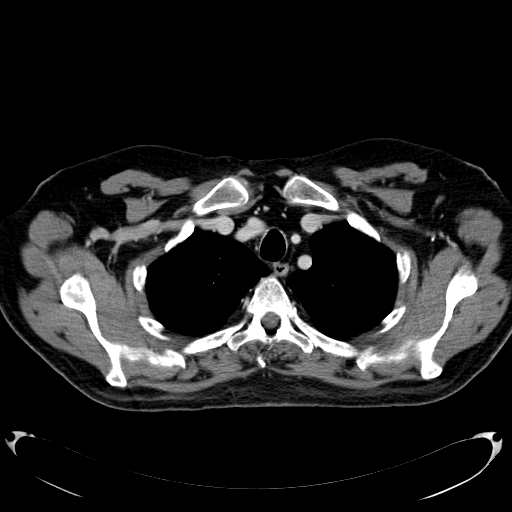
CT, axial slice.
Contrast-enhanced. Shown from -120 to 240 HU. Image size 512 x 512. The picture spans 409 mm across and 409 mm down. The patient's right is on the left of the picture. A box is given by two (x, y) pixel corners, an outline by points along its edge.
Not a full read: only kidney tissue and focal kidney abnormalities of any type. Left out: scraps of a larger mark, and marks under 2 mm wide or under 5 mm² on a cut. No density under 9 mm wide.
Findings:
The slice lies above the level of the kidneys, by roughly 21 cm; no kidney tissue is cut.